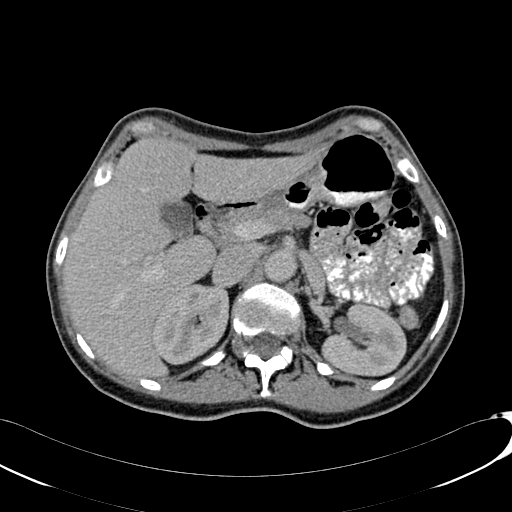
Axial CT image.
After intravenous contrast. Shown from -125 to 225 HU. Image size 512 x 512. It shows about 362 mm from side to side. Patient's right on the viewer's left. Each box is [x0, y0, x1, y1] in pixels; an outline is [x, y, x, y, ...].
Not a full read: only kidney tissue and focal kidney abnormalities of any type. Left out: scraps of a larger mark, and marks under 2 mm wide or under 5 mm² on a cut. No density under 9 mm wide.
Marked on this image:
Right kidney tissue: [150, 284, 231, 367]. The left renal parenchyma is at [320, 303, 409, 378], at the level of its mid portion.
No focal lesion is recorded in either kidney on this cut.